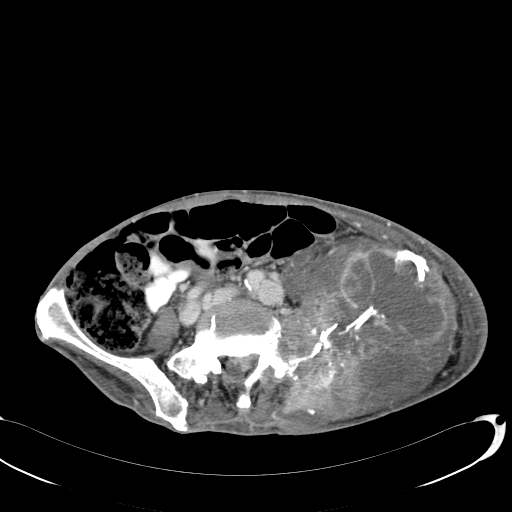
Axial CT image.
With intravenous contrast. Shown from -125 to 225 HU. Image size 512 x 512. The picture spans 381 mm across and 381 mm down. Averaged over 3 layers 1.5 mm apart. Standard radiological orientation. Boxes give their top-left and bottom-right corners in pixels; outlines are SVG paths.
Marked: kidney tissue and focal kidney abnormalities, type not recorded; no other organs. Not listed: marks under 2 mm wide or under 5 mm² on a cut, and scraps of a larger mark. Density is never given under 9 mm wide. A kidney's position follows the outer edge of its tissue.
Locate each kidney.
No kidney is on this slice, which lies less than 3 cm below the level of the kidney.
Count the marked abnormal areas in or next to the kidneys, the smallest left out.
None.